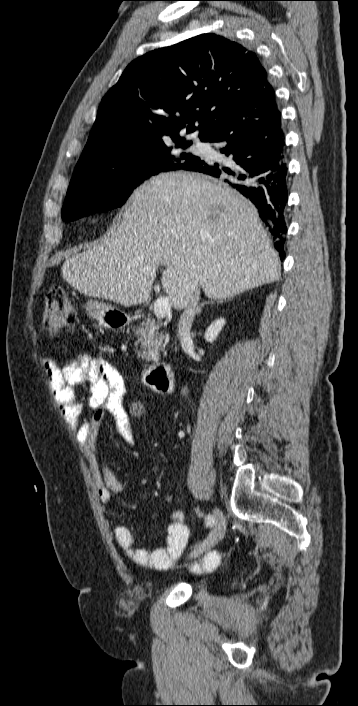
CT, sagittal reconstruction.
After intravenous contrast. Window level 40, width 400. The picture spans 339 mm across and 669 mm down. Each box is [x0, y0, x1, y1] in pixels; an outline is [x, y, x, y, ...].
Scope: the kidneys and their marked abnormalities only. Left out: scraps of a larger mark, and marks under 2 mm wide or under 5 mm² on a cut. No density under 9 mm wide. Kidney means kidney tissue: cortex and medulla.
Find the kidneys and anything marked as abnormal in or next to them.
The right renal parenchyma is at [203, 316, 227, 344].
No focal abnormality is marked in the right kidney on this image.